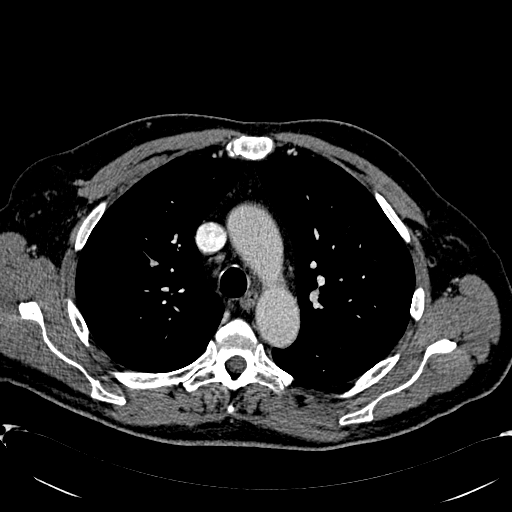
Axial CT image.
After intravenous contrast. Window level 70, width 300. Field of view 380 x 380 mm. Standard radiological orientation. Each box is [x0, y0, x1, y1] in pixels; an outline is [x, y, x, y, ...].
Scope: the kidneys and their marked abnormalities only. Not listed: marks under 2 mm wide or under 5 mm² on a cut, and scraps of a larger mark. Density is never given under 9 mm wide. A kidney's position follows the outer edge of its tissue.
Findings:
No kidney is on this slice, which lies about 21 cm above the level of the kidney.